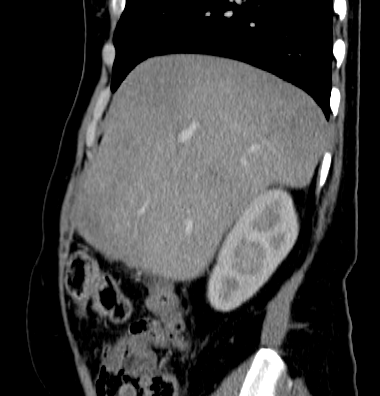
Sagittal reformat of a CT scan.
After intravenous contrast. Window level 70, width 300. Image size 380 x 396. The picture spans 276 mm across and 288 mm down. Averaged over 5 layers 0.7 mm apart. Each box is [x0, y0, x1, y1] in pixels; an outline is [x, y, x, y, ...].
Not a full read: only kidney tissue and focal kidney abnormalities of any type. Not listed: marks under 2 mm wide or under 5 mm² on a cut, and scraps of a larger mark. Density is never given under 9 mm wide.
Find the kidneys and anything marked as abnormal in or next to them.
The right renal parenchyma is at [203, 186, 301, 314].
No lesion is recorded in the right kidney on this cut.